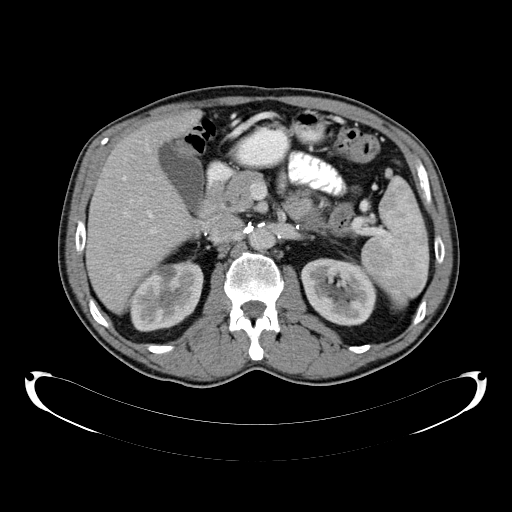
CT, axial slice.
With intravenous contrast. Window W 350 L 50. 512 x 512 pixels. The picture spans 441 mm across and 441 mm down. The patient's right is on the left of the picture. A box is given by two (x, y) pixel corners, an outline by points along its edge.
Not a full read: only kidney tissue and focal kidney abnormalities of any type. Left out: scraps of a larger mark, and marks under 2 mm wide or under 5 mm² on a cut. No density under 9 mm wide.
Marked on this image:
Right kidney tissue: outline (188, 261) (199, 266) (201, 268) (203, 275) (201, 296) (195, 309) (181, 322) (172, 326) (162, 327) (161, 329) (149, 331) (138, 330) (132, 323) (130, 303) (131, 298) (134, 295) (139, 283) (154, 269) (157, 269) (158, 271) (157, 274) (161, 275) (165, 279) (173, 277) (176, 273) (174, 270) (175, 270) (171, 266) (184, 264), at the level of its upper third. Left kidney (300, 257)-(378, 327).
The right kidney has a focal lesion of 9 by 9 mm, lateral part, at (135, 293)-(146, 305). Focal lesion of the right kidney, anterior part, 16 by 12 mm, at (156, 265)-(177, 280); mean about 30 HU, hypodense to the adjacent parenchyma (100 HU).
No focal abnormality is marked in the left kidney on this image.
Summary: two marked focal lesions, the largest 16 by 12 mm on the right.